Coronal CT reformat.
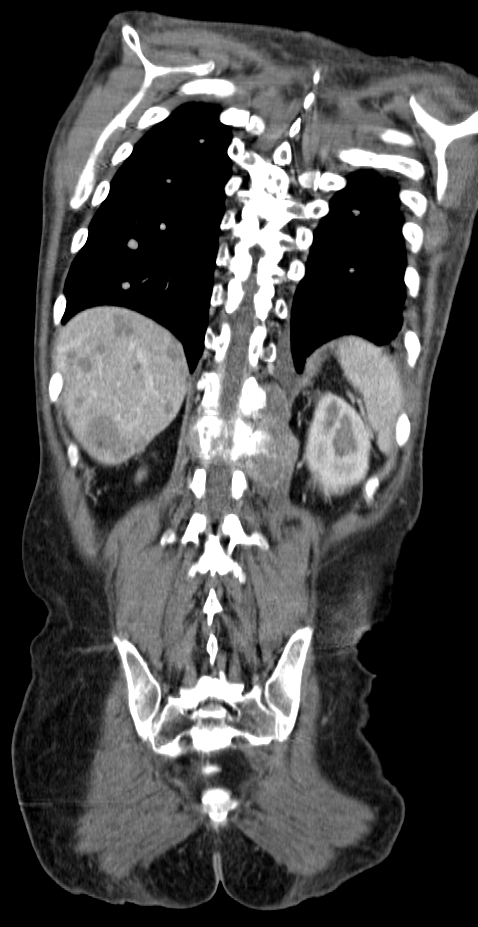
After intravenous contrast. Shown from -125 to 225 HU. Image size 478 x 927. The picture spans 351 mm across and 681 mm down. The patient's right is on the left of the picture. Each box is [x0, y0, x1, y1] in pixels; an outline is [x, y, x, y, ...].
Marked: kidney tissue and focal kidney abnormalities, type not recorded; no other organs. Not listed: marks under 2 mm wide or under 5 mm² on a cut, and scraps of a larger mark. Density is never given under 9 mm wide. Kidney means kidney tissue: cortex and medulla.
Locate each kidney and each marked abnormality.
The right kidney is barely touched by this cut. Left kidney tissue: [305, 393, 372, 494].
No focal abnormality is recorded in the left kidney on this cut.